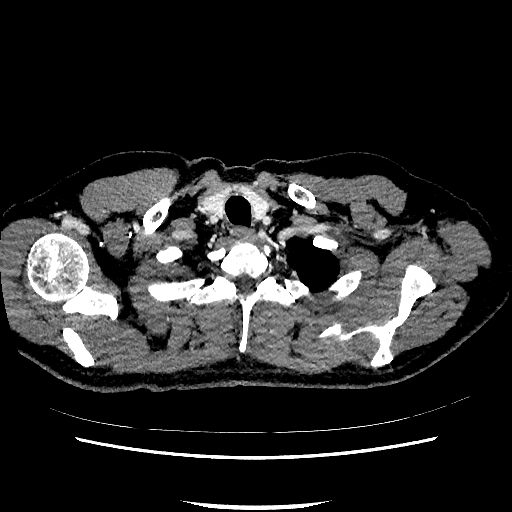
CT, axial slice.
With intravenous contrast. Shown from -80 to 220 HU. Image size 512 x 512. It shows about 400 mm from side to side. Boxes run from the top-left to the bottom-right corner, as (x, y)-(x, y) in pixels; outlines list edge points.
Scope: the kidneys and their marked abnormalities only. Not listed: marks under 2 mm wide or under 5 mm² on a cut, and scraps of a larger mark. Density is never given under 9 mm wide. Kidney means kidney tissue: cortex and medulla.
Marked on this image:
The slice lies above the level of the kidneys, by about 26 cm; no kidney tissue is cut.